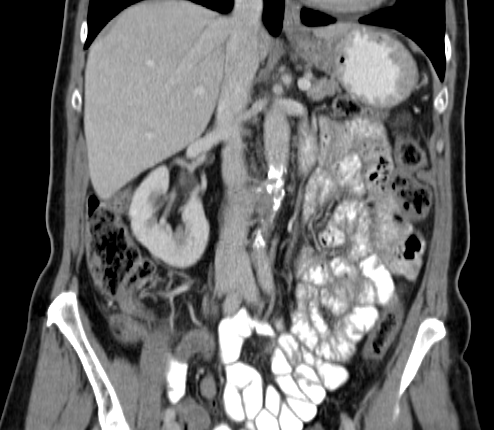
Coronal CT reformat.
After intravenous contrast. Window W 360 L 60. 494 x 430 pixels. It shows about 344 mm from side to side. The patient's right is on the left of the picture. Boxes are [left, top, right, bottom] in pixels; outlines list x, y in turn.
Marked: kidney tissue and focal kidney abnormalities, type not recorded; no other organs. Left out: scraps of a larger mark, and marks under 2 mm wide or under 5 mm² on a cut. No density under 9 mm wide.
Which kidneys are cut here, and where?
Right kidney [127, 164, 210, 269]. The left kidney is not seen on this cut.
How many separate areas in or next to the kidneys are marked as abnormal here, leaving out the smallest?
None to list on this cut.